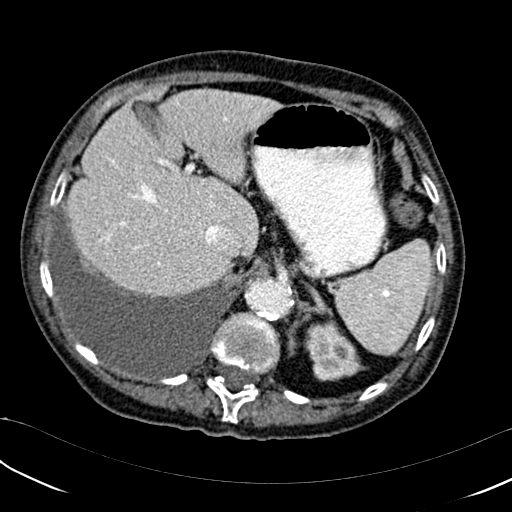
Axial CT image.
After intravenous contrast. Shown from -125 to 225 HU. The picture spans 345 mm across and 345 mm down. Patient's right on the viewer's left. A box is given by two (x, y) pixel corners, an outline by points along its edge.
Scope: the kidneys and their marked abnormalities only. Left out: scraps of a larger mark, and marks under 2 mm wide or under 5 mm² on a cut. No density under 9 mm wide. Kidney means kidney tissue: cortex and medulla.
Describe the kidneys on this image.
No right kidney on this image. Left kidney tissue: (305, 323)-(358, 382), at the level of its upper pole.
1.1 x 0.7 cm focal abnormality of the left kidney, at (332, 344)-(348, 361).